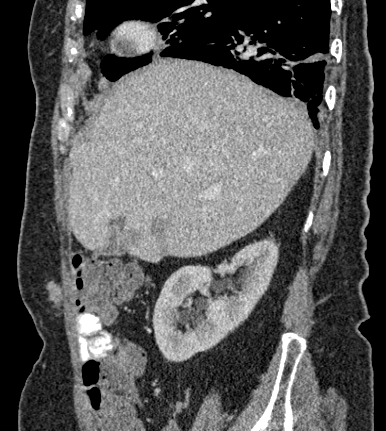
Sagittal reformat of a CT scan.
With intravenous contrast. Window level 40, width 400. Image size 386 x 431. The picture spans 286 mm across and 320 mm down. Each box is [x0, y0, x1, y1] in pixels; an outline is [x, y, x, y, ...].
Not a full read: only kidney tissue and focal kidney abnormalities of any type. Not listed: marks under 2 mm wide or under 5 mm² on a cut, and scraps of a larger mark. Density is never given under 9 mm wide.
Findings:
Right kidney tissue: [151, 238, 281, 364].
No abnormality is recorded in the right kidney on this cut.